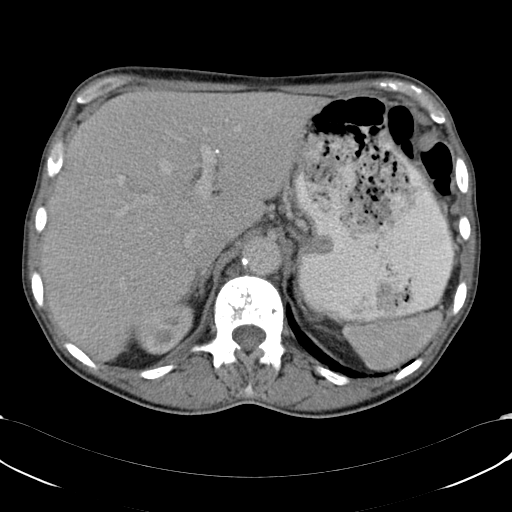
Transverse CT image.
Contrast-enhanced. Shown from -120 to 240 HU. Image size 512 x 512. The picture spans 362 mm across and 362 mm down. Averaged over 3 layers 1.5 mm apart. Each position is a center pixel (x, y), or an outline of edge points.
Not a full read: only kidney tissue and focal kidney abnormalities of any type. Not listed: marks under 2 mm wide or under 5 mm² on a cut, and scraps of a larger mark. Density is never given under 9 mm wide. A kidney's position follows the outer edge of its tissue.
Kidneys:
Right kidney tissue: outline (180, 304) (188, 304) (192, 307) (192, 329) (190, 326) (186, 335) (168, 353) (150, 354) (141, 346) (136, 333) (137, 327) (143, 320) (152, 314), cut through its upper pole. The left kidney ends at about this level.
The right kidney shows no marked focal abnormality here.